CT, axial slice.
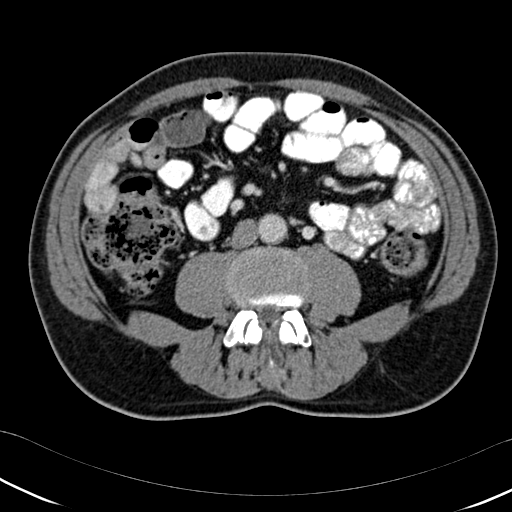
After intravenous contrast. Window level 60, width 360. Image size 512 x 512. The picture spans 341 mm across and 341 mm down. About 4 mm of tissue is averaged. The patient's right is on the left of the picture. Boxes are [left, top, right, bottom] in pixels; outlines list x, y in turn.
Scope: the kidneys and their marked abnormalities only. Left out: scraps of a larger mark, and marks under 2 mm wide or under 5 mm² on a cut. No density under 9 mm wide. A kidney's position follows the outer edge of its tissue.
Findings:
The slice lies below the level of the kidneys, by less than 3 cm; no kidney tissue is cut.